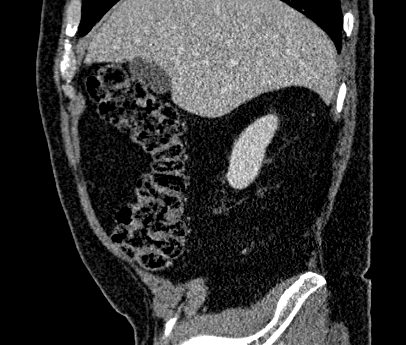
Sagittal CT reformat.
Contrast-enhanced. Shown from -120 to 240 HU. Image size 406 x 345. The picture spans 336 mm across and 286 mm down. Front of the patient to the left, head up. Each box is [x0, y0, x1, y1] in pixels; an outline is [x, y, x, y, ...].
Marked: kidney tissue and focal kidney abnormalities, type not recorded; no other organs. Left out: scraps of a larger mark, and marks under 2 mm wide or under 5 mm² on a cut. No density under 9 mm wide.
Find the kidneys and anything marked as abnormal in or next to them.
Right kidney tissue: [225, 114, 281, 189].